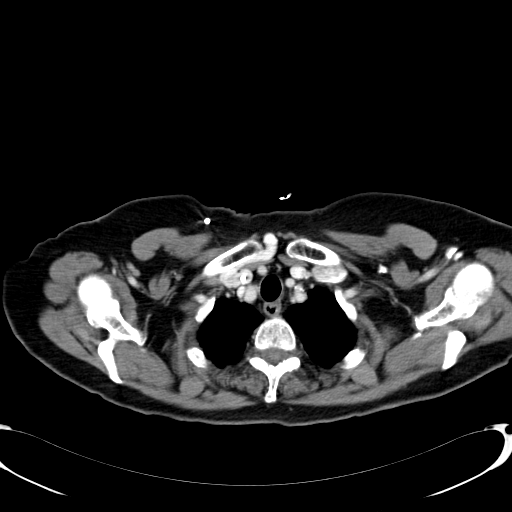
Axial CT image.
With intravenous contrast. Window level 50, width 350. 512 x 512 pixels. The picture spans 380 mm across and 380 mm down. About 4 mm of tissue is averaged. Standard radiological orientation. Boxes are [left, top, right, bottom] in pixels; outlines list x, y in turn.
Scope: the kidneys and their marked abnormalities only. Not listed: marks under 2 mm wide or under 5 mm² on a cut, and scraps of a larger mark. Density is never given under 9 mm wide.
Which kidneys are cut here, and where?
The slice lies above the level of the kidneys, by roughly 24 cm; no kidney tissue is cut.
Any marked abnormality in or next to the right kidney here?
No.
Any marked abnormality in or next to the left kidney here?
No.